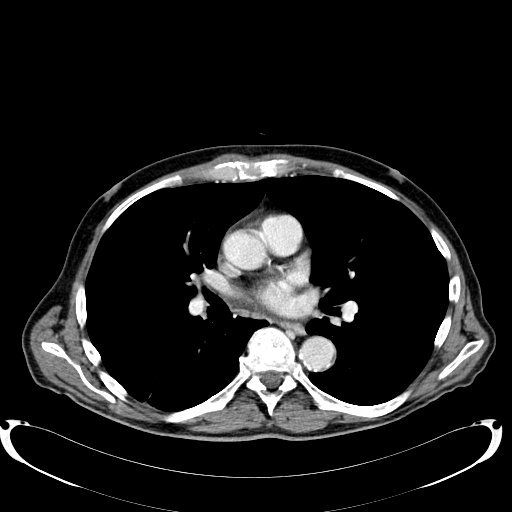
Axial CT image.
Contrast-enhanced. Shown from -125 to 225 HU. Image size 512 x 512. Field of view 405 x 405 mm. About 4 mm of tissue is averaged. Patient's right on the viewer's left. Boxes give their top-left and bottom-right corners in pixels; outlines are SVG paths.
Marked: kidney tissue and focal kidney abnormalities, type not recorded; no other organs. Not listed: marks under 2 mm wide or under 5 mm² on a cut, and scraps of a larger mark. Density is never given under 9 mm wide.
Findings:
The slice lies above the level of the kidney, by roughly 15 cm; no kidney tissue is cut.